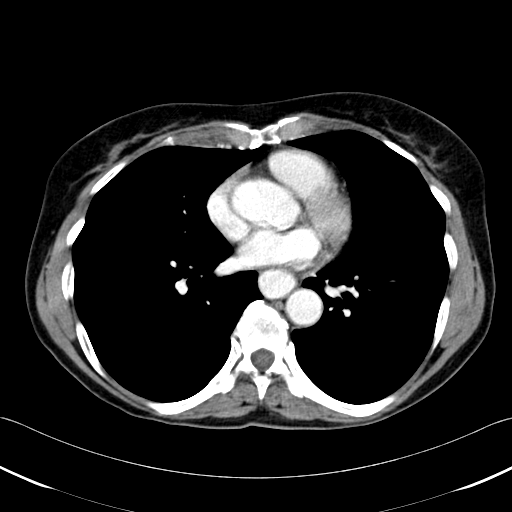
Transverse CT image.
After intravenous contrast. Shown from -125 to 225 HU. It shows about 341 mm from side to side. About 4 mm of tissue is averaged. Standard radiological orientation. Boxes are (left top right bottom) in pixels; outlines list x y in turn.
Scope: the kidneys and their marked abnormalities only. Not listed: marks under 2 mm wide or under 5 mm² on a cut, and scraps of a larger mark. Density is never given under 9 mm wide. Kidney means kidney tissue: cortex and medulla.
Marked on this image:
This slice is about 8 cm above the level of the kidneys and shows no kidney.